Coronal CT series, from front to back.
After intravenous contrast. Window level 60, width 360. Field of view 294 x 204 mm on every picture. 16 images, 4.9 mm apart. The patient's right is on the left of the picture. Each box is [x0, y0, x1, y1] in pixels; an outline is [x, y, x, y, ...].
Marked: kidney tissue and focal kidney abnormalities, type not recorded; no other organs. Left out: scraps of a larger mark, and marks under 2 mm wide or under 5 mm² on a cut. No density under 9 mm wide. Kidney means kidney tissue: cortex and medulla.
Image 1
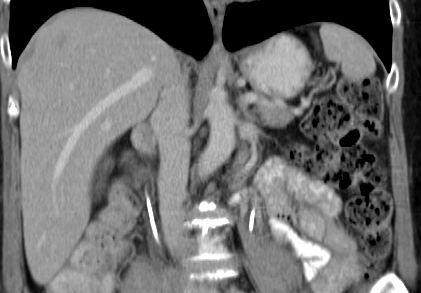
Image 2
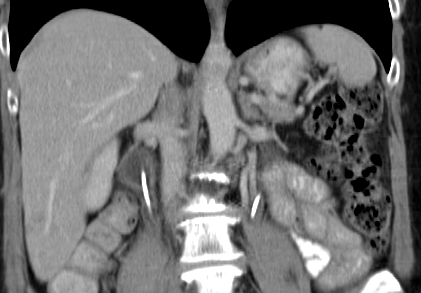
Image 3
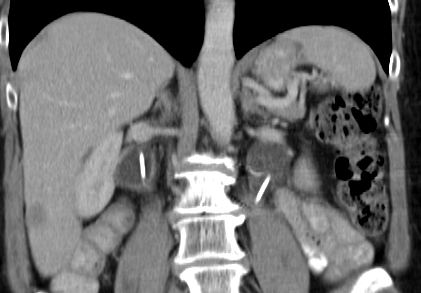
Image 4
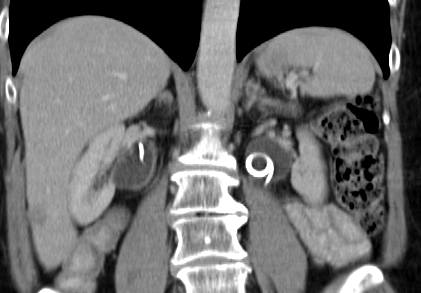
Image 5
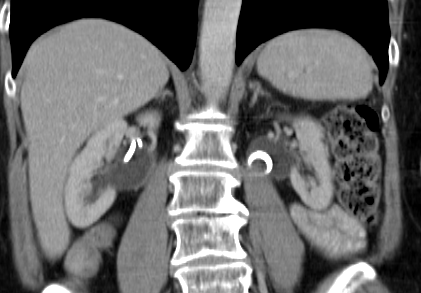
The right kidney comes into view on image 2. Left kidney: first seen on image 3. On image 2, right kidney [82, 138, 120, 212]. No abnormality is marked on images 1 to 5.
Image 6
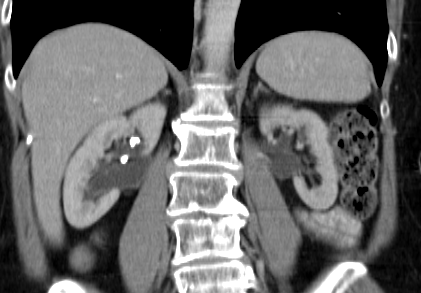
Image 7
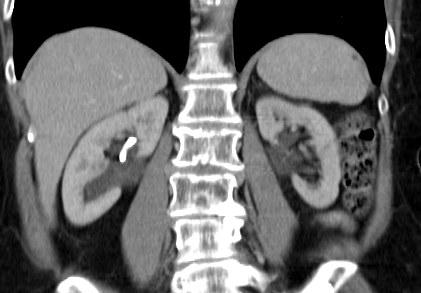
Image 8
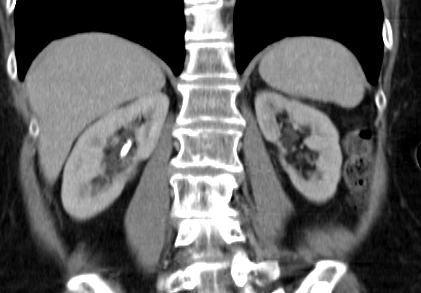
On image 6, right kidney [62, 100, 167, 231] and left kidney [258, 103, 340, 215]. No abnormality is marked on images 6 to 8.
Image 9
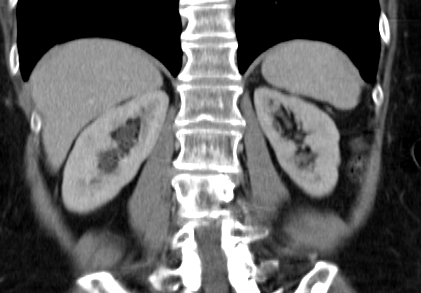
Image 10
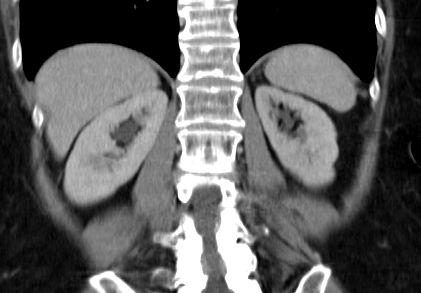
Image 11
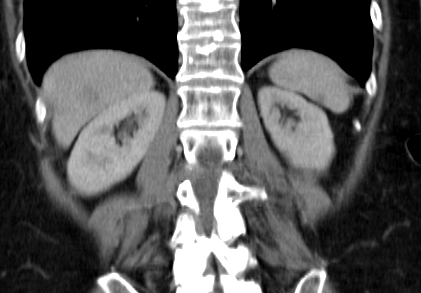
Image 9: right kidney [61, 88, 171, 214] and left kidney [252, 85, 342, 199]. No abnormality is marked on images 9 to 11.
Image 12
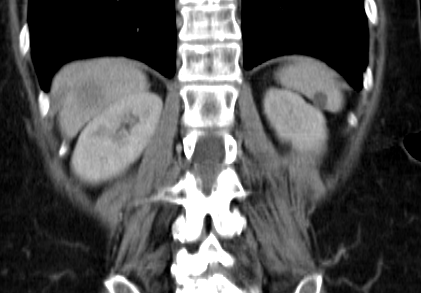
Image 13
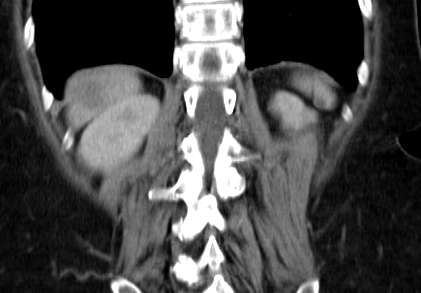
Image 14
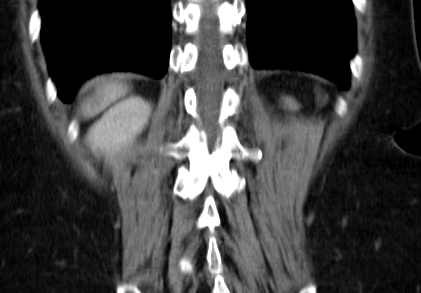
On image 13, right kidney [77, 92, 160, 172] and left kidney [270, 90, 318, 133]. No abnormality is marked on images 12 to 14. Left kidney: last seen on image 13.
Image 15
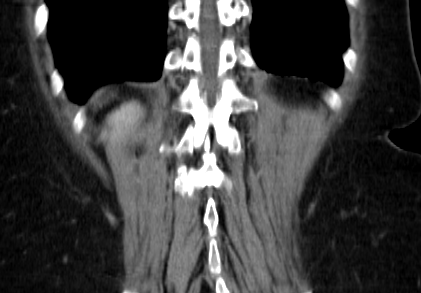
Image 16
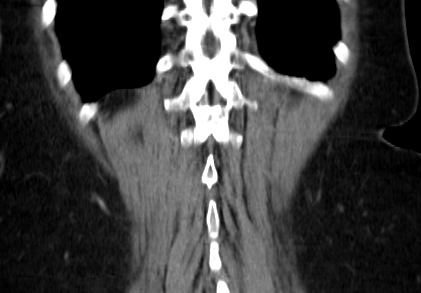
Image 15: right kidney [106, 99, 144, 131]. Images 15 to 16: no abnormality recorded. Right kidney: last seen on image 15.
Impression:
The right kidney measures about 11.5 cm from pole to pole (tissue volume about 130 mL), with no marked abnormalities.
The left kidney measures about 10 cm from pole to pole (tissue volume about 80 mL), with no marked abnormalities.